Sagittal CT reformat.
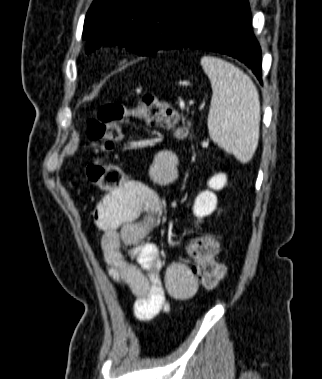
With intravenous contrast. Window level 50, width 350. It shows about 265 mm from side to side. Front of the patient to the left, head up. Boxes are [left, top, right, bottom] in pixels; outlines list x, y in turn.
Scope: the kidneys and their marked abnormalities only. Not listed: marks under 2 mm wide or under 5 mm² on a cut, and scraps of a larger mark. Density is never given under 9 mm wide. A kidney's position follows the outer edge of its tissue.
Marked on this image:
The left renal parenchyma is at [192, 173, 228, 220].
No focal abnormality is recorded in the left kidney on this cut.